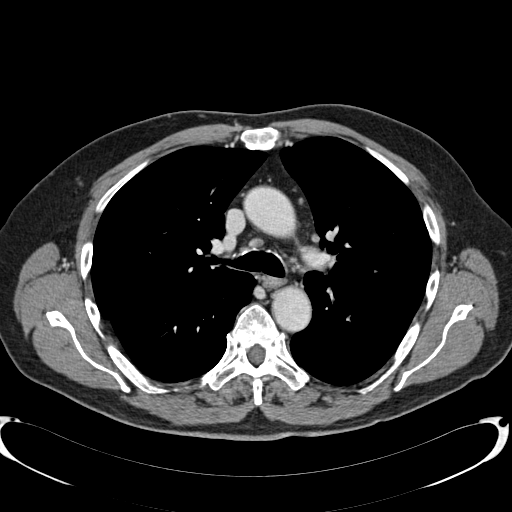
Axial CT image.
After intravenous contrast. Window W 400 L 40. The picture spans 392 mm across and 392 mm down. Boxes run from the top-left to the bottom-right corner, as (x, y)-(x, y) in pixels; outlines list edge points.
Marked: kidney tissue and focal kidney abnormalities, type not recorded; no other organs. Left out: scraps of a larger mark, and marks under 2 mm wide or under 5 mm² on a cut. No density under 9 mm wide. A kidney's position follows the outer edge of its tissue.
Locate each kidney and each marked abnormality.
The slice lies above the level of the kidneys, by roughly 18 cm; no kidney tissue is cut.